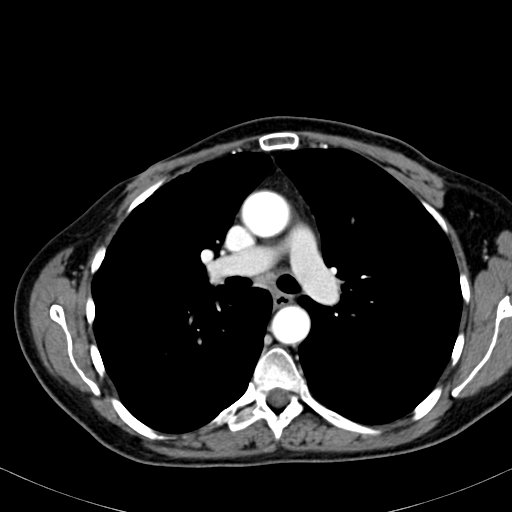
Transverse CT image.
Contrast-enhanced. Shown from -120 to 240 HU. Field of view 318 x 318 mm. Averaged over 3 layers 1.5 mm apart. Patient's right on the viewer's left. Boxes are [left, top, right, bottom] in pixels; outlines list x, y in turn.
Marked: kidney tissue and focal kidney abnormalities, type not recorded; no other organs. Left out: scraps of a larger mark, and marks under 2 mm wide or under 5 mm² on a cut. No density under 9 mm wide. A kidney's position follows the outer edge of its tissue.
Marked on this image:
This slice is about 15 cm above the level of the kidneys and shows no kidney.